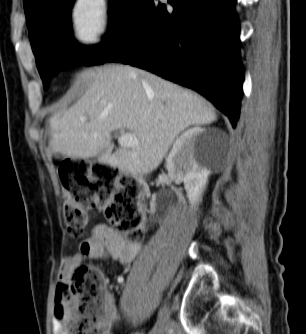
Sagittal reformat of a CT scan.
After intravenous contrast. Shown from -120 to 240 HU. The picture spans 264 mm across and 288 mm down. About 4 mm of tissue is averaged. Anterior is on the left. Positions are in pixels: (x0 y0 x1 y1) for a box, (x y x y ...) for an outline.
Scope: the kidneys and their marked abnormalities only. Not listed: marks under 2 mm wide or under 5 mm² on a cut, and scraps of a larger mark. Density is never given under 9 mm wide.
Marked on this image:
Right kidney tissue: outline (195 126 204 126 204 131 200 133 194 140 193 157 201 167 215 172 209 178 202 197 199 200 199 202 195 205 191 204 189 197 184 189 184 181 180 178 173 178 169 175 167 170 167 159 173 146 181 134).
40 mm focal abnormality of the right kidney, posterior upper pole, outline (206 127 215 127 221 129 226 132 230 138 229 140 232 145 229 151 229 160 231 165 222 171 209 171 205 168 201 168 193 158 194 138); about 10 HU inside, near water density, darker than the nearby kidney tissue (about 85 HU).